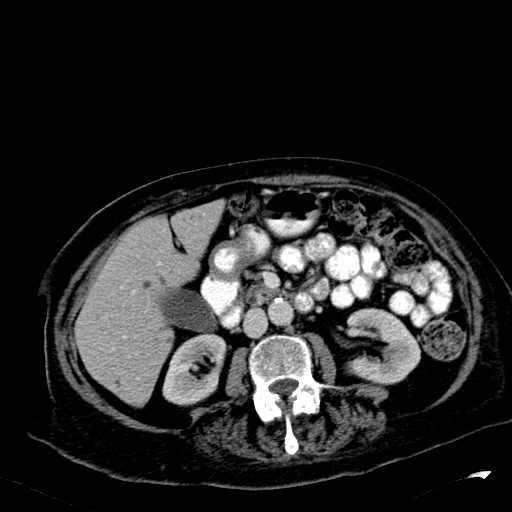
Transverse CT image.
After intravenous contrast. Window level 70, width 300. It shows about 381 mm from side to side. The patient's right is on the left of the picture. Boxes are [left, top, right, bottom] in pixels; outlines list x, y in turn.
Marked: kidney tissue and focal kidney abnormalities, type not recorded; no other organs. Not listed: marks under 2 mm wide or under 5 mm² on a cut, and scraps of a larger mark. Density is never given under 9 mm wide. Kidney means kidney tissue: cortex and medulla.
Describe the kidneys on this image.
The right renal parenchyma is at [160, 332, 229, 408]. The left renal parenchyma is at [346, 307, 423, 387]; the slice crosses its middle third.
No abnormality is recorded in the right kidney on this cut.